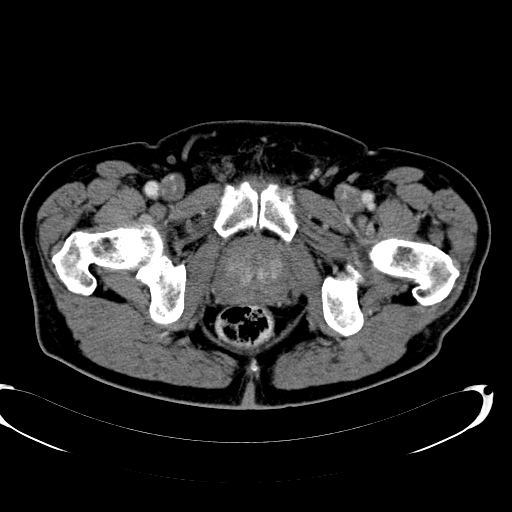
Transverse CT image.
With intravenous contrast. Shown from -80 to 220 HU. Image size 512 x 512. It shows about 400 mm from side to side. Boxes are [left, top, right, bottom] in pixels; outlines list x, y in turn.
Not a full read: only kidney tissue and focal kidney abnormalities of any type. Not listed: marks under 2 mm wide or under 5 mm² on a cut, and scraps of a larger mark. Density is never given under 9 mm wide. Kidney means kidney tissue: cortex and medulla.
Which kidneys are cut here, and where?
This slice is roughly 19 cm below the level of the kidney and shows no kidney.
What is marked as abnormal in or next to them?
None.